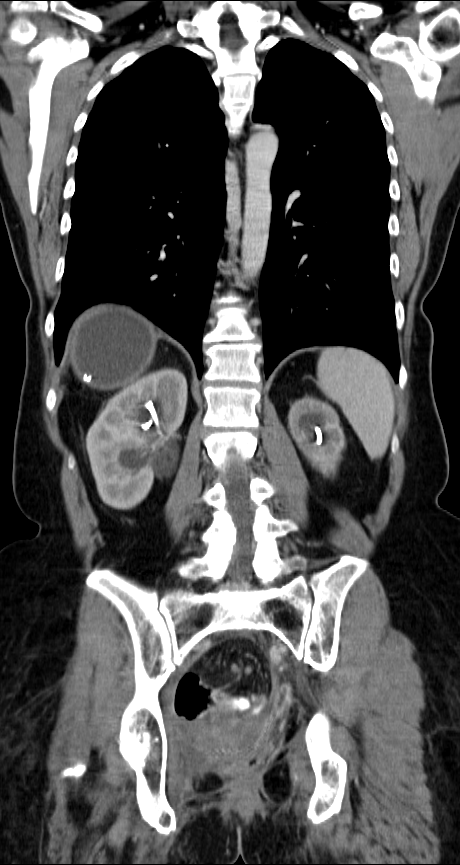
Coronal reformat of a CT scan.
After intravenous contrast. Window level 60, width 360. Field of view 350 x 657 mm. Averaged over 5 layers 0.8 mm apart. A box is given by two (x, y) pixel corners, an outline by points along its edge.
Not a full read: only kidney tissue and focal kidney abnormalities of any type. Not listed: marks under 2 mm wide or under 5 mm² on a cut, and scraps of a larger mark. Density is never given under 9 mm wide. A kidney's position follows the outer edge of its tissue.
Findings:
Right kidney tissue: outline (162, 369) (171, 369) (178, 371) (187, 382) (187, 404) (185, 409) (185, 415) (177, 430) (173, 433) (168, 433) (166, 432) (164, 426) (162, 412) (158, 409) (162, 408) (161, 405) (158, 405) (156, 403) (142, 403) (136, 407) (138, 409) (141, 409) (138, 416) (134, 417) (131, 420) (127, 431) (153, 433) (153, 436) (147, 437) (143, 443) (137, 443) (136, 443) (141, 444) (141, 447) (132, 448) (121, 458) (124, 463) (130, 468) (133, 468) (147, 463) (148, 461) (152, 461) (154, 468) (154, 479) (150, 493) (134, 507) (128, 510) (122, 510) (107, 504) (100, 495) (95, 483) (94, 475) (91, 471) (90, 458) (86, 446) (87, 434) (105, 405) (118, 392) (140, 378). Left kidney tissue: outline (302, 397) (313, 397) (319, 399) (335, 409) (339, 417) (340, 425) (345, 438) (345, 447) (341, 453) (339, 466) (334, 474) (327, 476) (317, 468) (312, 466) (306, 459) (301, 449) (294, 440) (292, 434) (289, 431) (288, 416) (290, 409).
No focal abnormality is marked in either kidney on this image.